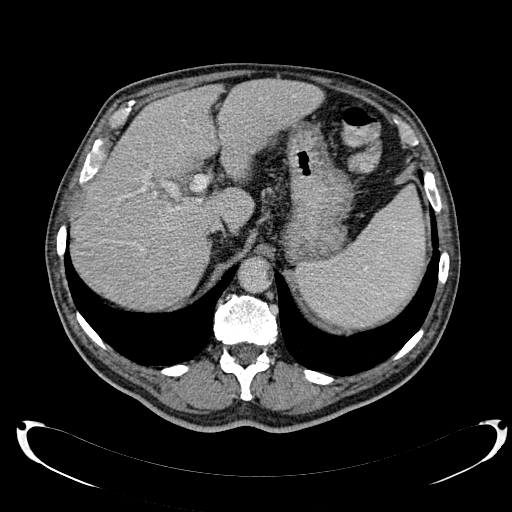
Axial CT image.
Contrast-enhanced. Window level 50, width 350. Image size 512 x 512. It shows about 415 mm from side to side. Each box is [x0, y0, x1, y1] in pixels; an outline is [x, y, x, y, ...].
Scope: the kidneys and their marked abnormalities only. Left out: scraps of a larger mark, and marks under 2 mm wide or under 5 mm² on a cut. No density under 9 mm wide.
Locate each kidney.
This slice is about 4 cm above the level of the kidneys and shows no kidney.
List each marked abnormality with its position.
None.